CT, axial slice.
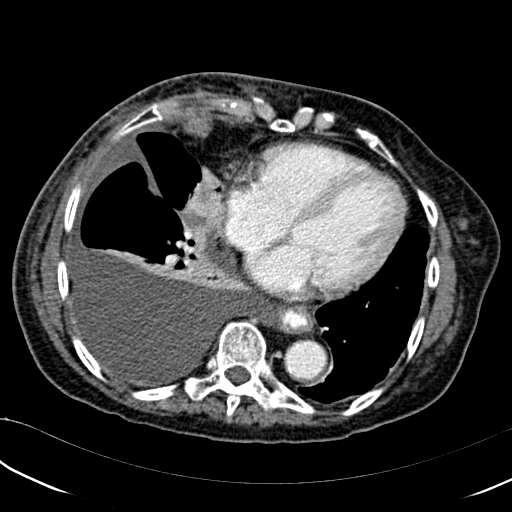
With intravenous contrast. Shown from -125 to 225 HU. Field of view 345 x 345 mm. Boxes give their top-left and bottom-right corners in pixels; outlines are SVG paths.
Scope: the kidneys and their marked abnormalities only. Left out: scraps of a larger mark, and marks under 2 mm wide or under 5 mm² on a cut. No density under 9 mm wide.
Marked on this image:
No kidney is on this slice, which lies about 7 cm above the level of the kidney.